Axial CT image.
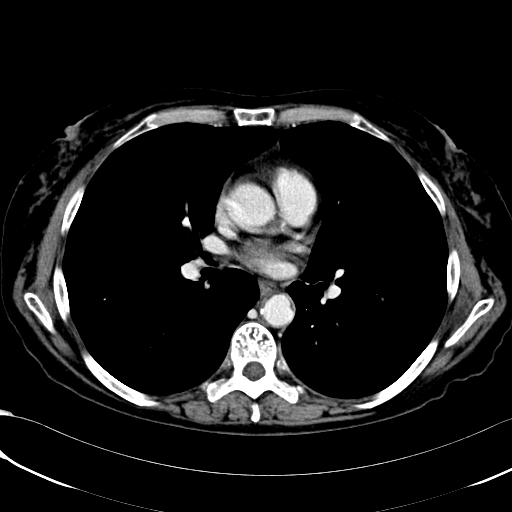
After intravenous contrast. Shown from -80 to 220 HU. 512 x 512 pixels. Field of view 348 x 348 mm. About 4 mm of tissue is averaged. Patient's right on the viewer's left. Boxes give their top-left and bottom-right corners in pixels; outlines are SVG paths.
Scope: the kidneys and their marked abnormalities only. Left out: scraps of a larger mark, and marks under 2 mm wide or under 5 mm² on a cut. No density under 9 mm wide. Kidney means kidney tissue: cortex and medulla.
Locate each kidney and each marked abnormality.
No kidney is on this slice, which lies roughly 13 cm above the level of the kidneys.